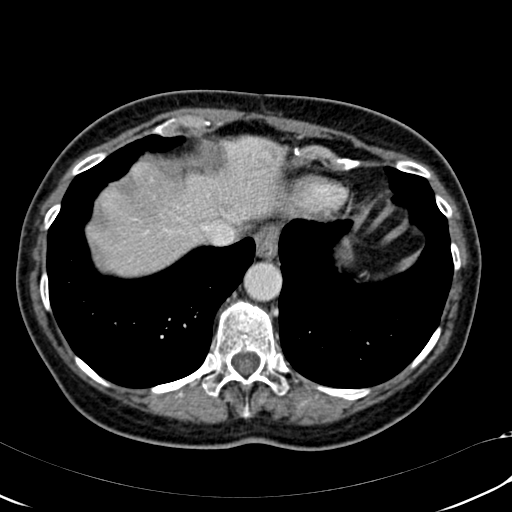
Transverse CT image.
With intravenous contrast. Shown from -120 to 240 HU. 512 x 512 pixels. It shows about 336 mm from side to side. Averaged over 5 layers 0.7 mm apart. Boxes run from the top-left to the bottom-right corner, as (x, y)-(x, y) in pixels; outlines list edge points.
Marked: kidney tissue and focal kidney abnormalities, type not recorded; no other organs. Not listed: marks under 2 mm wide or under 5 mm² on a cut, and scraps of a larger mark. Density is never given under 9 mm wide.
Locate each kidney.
The slice lies above the level of the kidneys, by roughly 4 cm; no kidney tissue is cut.
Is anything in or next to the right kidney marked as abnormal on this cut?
No.
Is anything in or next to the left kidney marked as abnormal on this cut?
No.